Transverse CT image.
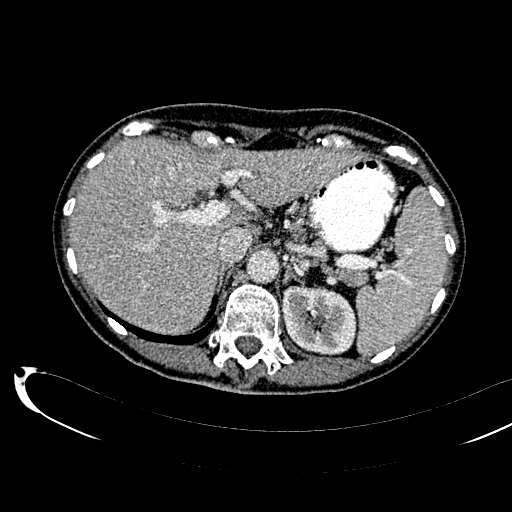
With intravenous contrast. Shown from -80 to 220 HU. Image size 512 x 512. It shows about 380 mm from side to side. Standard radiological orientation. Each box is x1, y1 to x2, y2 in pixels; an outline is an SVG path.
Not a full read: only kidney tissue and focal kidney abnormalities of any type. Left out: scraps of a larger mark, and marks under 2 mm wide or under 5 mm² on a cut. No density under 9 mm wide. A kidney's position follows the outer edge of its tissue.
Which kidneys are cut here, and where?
No right kidney on this image. Left kidney tissue: outline M288 287H306L313 288L314 290L321 288L322 290L333 291L336 294L341 295L343 298L348 300L350 306L352 307L354 317L356 318V335L354 336L352 346L346 352L338 355L315 353L300 348L298 345L295 344L287 332L284 320L283 294L284 290Z.
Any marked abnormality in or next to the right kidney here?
No.
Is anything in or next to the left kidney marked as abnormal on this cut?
No. The left kidney shows no marked lesion here.